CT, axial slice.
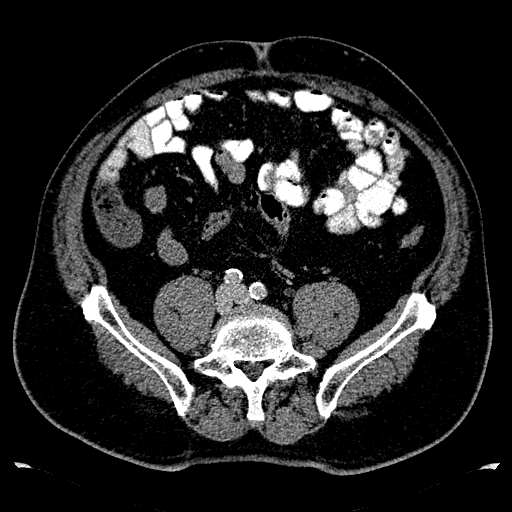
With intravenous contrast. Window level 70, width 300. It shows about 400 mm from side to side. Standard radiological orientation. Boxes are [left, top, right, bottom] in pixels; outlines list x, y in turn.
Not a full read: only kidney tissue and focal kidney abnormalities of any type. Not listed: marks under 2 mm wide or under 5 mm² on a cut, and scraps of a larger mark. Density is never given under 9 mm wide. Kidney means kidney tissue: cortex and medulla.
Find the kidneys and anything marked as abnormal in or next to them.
No kidney is on this slice, which lies about 5 cm below the level of the kidneys.